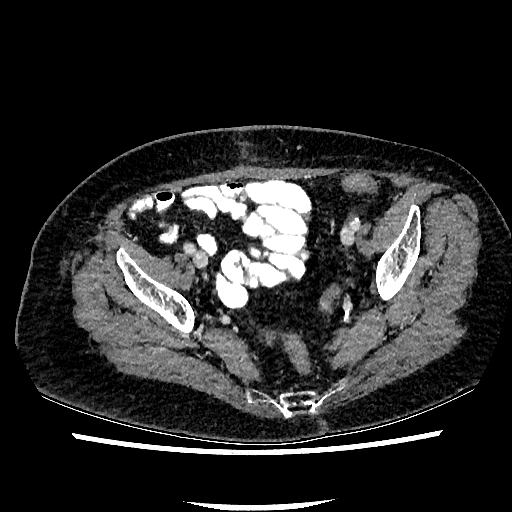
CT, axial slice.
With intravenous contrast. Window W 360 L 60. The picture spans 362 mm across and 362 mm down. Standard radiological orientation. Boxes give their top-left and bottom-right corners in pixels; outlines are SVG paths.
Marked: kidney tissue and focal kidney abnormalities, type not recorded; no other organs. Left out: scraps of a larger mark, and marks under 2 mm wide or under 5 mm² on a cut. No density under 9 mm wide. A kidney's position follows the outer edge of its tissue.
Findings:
The slice lies below the level of the kidneys, by roughly 11 cm; no kidney tissue is cut.